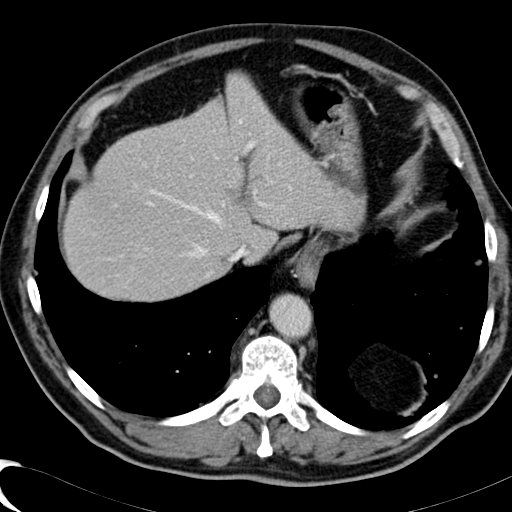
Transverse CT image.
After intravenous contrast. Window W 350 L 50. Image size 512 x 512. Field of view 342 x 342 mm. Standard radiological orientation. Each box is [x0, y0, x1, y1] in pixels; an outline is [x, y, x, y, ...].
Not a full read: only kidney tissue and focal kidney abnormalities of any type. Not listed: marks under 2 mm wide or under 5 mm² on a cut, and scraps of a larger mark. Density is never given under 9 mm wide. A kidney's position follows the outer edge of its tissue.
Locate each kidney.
This slice is roughly 5 cm above the level of the kidneys and shows no kidney.
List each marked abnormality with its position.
None.